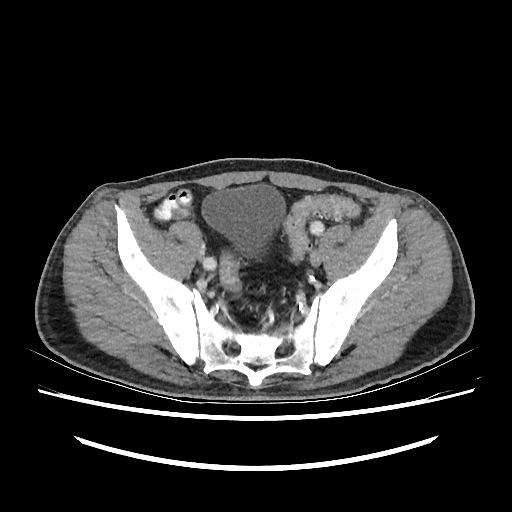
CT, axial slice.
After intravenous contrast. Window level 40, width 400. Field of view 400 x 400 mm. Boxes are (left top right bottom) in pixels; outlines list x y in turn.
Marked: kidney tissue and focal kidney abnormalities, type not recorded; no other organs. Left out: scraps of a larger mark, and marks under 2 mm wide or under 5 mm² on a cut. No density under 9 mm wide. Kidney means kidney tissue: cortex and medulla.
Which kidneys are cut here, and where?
This slice is about 11 cm below the level of the kidneys and shows no kidney.
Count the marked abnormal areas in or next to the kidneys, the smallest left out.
None.